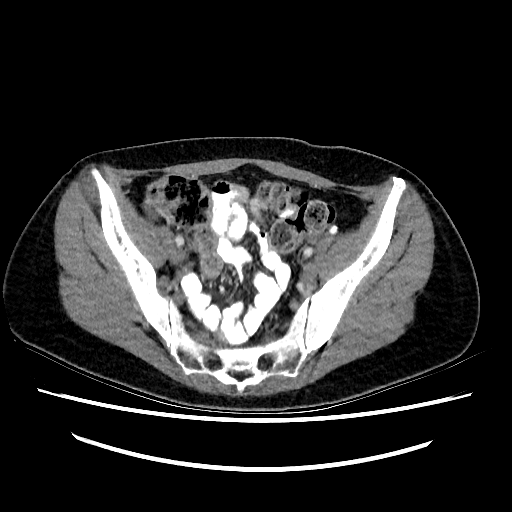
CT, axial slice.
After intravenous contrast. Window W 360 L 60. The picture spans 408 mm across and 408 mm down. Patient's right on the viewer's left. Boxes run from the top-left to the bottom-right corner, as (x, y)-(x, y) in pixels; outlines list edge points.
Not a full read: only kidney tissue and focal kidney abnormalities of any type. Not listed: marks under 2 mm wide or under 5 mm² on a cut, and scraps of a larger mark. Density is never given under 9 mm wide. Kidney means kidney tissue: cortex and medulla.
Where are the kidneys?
No kidney is on this slice, which lies about 12 cm below the level of the kidneys.
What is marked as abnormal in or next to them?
None.